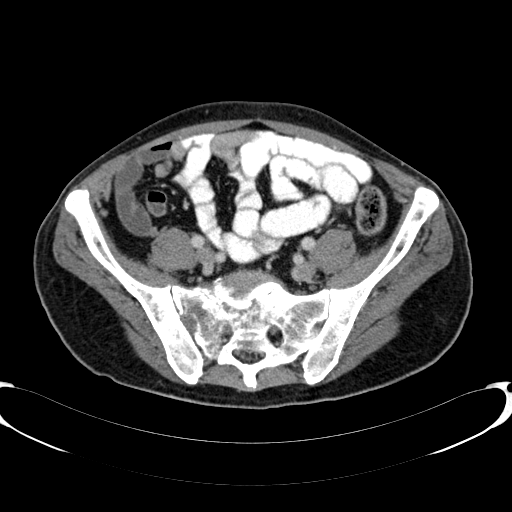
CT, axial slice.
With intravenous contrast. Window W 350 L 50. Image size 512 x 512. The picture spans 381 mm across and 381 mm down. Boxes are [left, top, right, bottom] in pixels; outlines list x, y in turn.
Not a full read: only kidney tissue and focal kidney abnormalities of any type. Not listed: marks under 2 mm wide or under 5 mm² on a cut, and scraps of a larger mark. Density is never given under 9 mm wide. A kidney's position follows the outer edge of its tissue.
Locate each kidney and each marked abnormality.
The slice lies below the level of the kidneys, by roughly 9 cm; no kidney tissue is cut.